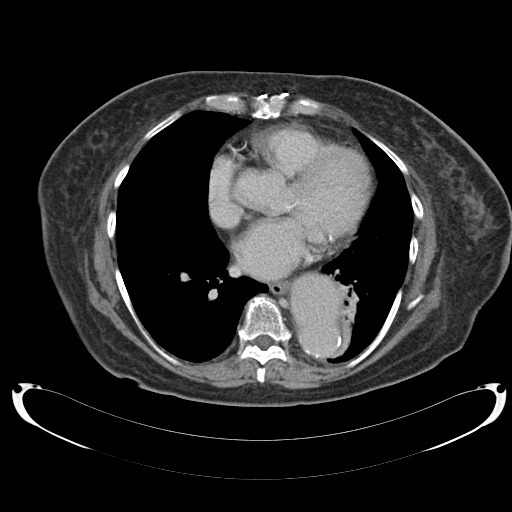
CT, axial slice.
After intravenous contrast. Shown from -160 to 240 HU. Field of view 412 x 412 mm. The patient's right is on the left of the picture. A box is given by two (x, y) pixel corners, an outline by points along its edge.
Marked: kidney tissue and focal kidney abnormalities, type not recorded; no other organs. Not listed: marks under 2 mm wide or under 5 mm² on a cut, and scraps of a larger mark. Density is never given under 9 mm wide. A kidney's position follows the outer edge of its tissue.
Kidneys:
This slice is about 10 cm above the level of the kidneys and shows no kidney.